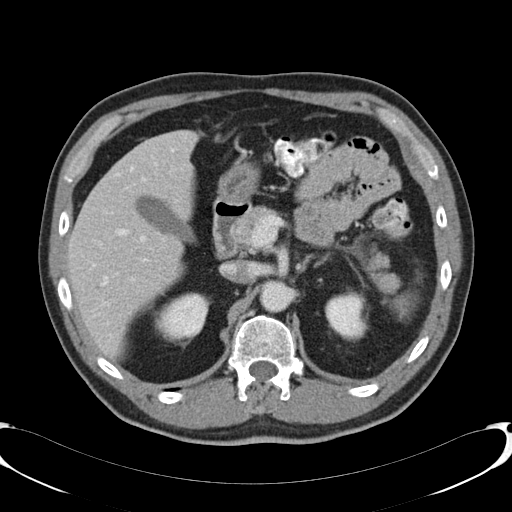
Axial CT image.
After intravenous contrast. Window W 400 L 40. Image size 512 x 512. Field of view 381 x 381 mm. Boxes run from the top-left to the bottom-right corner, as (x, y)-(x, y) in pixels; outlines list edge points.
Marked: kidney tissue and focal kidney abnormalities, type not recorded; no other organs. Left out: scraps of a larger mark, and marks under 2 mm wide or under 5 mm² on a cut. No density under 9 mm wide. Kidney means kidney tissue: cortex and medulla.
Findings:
Right kidney (158, 292)-(209, 337), at the level of its upper third. Left kidney (324, 293)-(366, 341), cut through its upper third.
No focal abnormality is marked in the right kidney on this image.